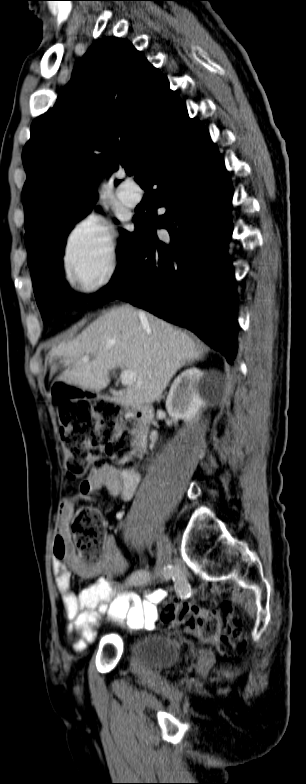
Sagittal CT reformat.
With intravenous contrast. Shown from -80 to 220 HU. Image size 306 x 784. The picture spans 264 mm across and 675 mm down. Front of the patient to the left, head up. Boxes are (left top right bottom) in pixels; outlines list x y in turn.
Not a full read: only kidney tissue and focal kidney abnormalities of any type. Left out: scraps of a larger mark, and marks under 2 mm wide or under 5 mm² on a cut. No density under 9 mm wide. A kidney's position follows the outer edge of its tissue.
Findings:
Right kidney tissue: outline (190 368 196 368 200 371 203 371 200 380 196 385 196 387 200 396 206 402 207 408 205 408 199 414 195 421 192 420 190 422 185 422 182 418 168 415 168 411 166 408 166 399 173 383 178 376 182 372).
| Finding and side | Description | Size on this cut | Attenuation | Position |
|---|---|---|---|---|
| focal abnormality, right kidney | posterior part | 33 x 28 mm | about 10 HU inside, near water density | outline (207 369 219 370 224 374 228 382 226 393 224 395 228 402 221 406 216 406 212 408 208 407 206 403 199 396 195 387 201 375) |